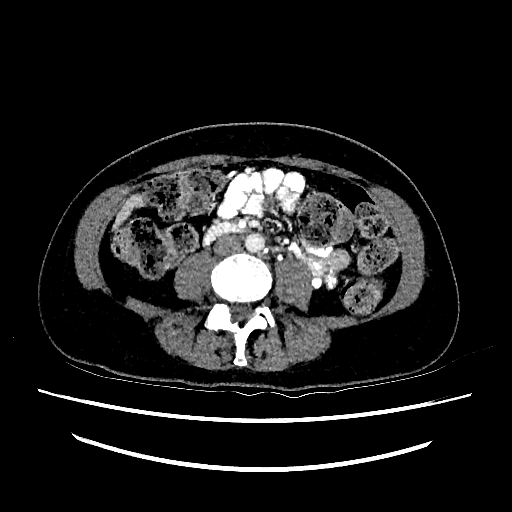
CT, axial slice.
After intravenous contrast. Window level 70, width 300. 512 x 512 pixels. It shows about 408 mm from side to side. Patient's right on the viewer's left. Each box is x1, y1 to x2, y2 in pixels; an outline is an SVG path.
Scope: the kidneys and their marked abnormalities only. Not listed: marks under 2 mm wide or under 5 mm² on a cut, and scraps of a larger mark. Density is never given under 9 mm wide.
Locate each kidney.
The slice lies below the level of the kidneys, by less than 3 cm; no kidney tissue is cut.
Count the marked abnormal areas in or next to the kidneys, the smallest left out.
None.